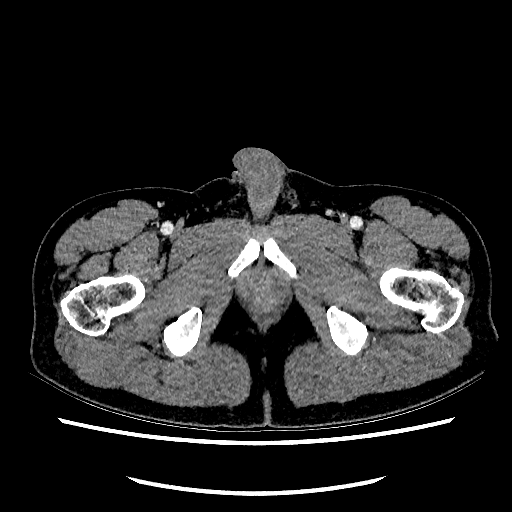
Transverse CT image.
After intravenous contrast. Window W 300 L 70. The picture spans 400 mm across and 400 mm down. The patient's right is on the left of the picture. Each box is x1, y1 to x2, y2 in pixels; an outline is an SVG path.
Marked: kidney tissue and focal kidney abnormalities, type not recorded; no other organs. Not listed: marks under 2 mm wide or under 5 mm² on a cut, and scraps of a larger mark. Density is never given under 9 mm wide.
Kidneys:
No kidney is on this slice, which lies roughly 22 cm below the level of the kidneys.